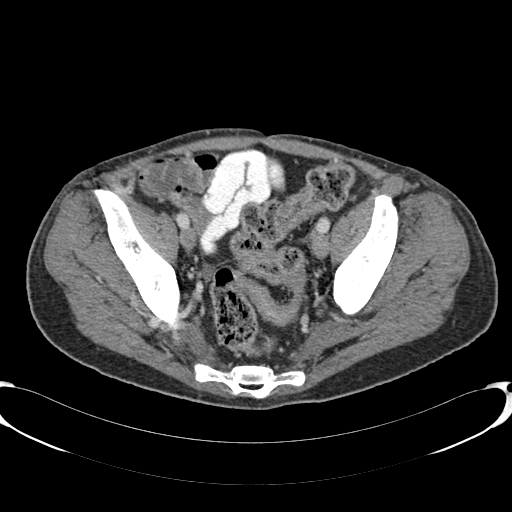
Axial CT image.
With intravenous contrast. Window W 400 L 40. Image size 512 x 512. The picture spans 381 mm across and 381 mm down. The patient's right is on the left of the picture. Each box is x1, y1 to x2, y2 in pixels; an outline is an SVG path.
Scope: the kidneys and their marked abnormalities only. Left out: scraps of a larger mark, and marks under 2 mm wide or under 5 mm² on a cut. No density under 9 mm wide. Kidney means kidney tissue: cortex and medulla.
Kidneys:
This slice is about 14 cm below the level of the kidneys and shows no kidney.